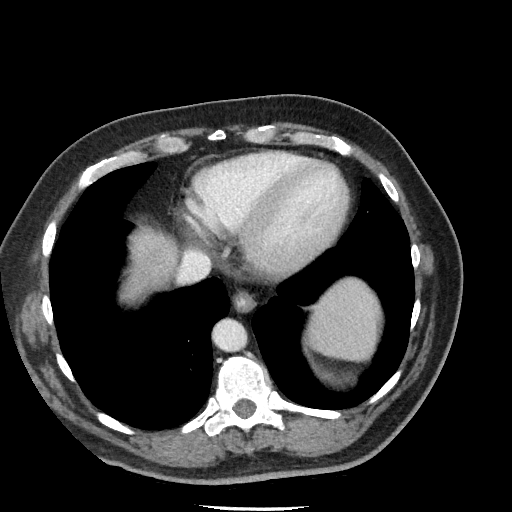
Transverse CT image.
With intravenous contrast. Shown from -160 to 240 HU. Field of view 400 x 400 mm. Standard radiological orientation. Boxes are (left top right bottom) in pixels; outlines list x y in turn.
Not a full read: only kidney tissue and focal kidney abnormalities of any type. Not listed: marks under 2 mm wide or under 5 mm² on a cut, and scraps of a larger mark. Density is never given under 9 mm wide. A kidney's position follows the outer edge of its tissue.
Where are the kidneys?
No kidney is on this slice, which lies about 3 cm above the level of the kidney.
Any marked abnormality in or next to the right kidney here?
No.
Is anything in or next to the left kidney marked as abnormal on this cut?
No.